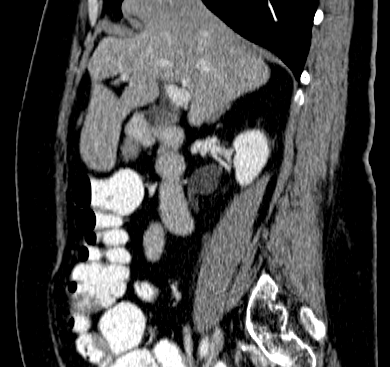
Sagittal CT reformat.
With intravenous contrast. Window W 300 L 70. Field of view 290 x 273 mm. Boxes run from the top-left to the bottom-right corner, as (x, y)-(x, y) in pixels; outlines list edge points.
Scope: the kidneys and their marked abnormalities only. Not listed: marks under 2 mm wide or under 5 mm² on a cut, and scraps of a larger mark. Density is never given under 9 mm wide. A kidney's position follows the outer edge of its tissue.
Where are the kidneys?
Right kidney tissue: (232, 127)-(270, 185).
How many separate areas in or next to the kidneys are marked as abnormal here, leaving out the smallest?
None.
No lesion is recorded in the right kidney on this cut.